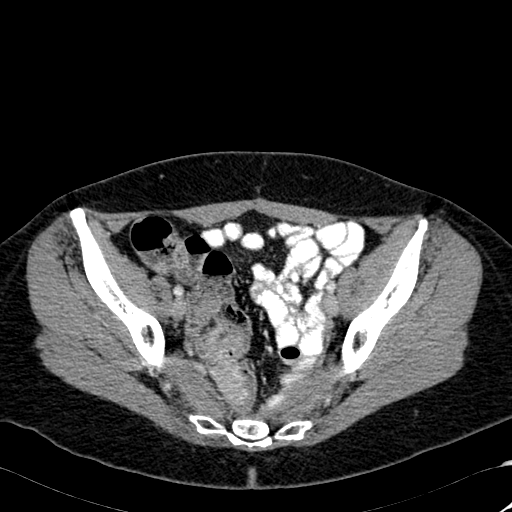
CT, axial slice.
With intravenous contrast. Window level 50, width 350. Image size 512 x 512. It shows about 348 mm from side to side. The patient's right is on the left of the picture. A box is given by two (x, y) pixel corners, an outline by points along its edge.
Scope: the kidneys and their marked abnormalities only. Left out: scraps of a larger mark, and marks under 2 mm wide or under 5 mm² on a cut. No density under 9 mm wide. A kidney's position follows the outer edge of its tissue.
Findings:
The slice lies below the level of the kidneys, by roughly 8 cm; no kidney tissue is cut.